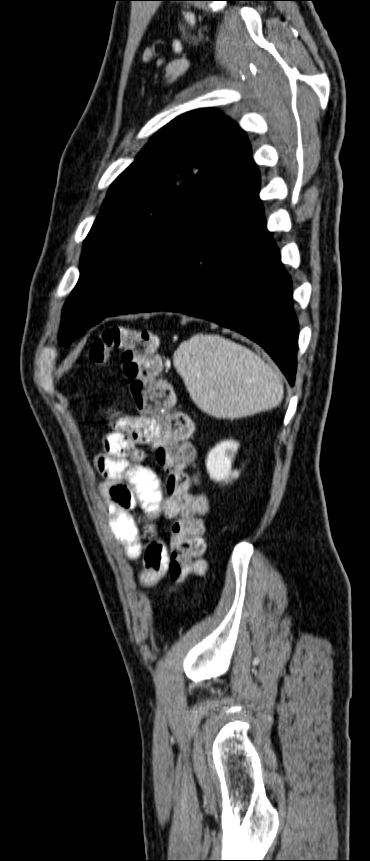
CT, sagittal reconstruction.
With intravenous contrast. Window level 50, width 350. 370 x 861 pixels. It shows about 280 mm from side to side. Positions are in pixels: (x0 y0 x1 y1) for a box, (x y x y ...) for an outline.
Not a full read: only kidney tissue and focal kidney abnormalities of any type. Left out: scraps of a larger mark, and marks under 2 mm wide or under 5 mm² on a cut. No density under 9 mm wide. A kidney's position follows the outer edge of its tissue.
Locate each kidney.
Left kidney tissue: outline (223 441 233 441 235 443 237 443 238 447 236 449 234 459 231 464 233 477 231 479 224 479 223 481 217 481 216 479 212 479 210 477 210 475 207 471 206 461 207 456 210 451).
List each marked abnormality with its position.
6 x 5 mm abnormality of the left kidney, at (224 448 234 458).